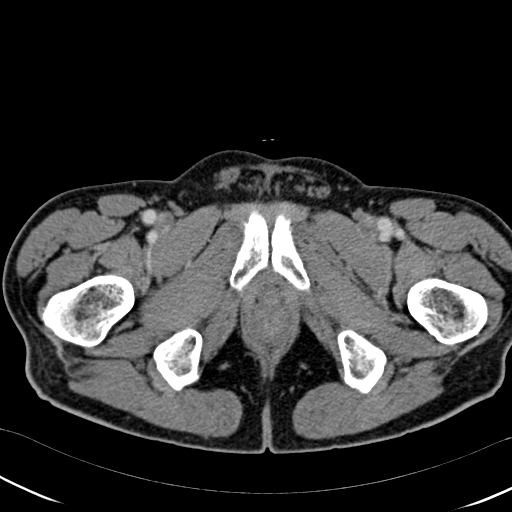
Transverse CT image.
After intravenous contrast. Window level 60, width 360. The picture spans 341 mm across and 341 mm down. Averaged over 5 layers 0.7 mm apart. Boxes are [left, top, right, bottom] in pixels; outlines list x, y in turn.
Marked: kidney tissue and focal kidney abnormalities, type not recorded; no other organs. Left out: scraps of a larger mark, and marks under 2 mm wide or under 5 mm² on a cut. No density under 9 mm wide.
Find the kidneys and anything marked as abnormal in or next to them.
This slice is roughly 22 cm below the level of the kidneys and shows no kidney.